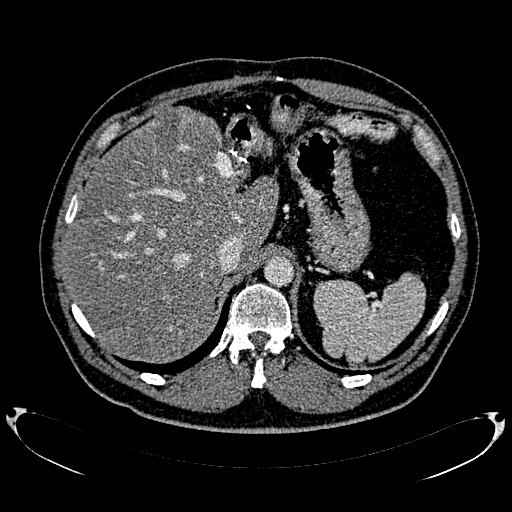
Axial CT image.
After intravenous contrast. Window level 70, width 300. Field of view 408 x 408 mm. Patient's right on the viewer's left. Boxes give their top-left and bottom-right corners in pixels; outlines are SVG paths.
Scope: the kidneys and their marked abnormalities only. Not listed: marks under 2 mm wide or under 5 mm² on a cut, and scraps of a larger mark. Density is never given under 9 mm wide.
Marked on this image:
No kidney is on this slice, which lies roughly 4 cm above the level of the kidneys.